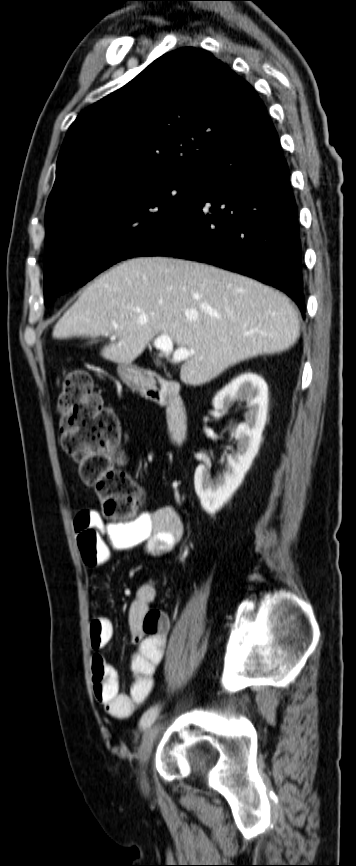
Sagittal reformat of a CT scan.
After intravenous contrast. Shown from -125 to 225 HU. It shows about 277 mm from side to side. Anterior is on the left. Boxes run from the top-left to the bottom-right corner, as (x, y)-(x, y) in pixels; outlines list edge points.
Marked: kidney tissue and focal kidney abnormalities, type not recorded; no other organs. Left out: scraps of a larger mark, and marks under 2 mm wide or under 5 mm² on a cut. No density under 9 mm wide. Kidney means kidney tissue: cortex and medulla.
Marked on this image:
Right kidney (192, 371)-(271, 516).
The right kidney shows no marked lesion here.